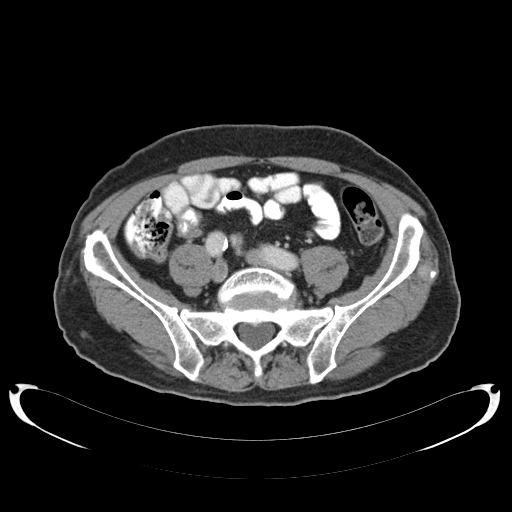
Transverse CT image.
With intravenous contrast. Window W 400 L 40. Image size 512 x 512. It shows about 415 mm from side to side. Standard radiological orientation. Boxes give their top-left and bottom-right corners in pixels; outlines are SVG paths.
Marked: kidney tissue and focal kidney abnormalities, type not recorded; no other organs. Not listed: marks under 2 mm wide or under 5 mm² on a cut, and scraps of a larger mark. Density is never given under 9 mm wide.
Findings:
This slice is about 7 cm below the level of the kidneys and shows no kidney.